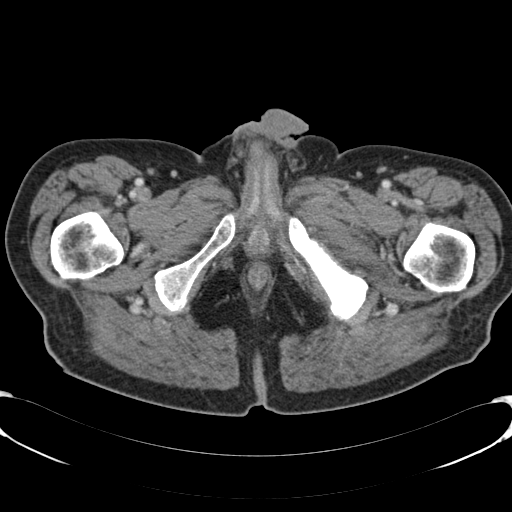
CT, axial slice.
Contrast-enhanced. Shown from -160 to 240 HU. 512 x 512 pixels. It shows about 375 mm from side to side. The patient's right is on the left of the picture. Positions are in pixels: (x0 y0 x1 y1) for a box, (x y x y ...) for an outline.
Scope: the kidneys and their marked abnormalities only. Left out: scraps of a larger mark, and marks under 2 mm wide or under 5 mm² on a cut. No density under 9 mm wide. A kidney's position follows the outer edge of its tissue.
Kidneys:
This slice is roughly 23 cm below the level of the kidneys and shows no kidney.